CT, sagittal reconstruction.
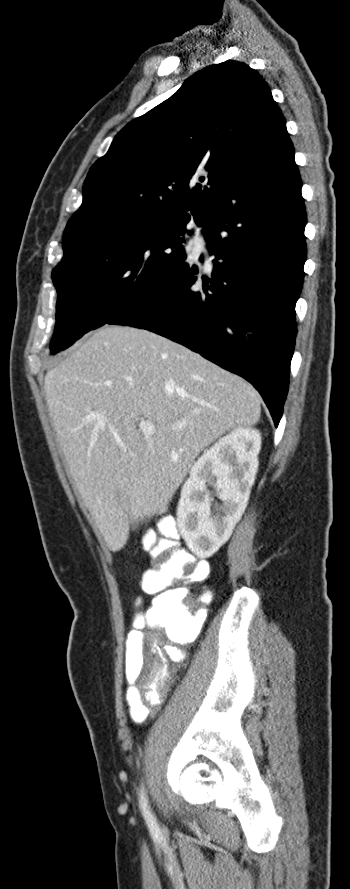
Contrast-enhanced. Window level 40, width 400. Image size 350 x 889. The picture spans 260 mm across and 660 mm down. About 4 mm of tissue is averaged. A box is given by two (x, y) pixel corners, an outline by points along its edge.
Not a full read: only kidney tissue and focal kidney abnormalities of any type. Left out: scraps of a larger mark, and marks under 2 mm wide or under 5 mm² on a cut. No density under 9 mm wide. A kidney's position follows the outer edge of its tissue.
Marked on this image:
Right kidney (175, 427)-(263, 560).
No focal abnormality is marked in the right kidney on this image.